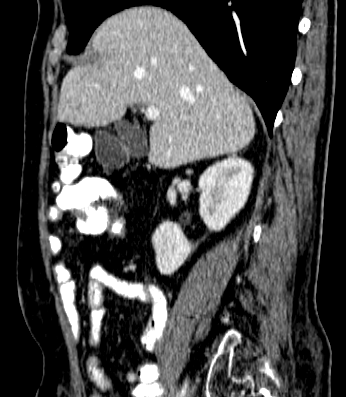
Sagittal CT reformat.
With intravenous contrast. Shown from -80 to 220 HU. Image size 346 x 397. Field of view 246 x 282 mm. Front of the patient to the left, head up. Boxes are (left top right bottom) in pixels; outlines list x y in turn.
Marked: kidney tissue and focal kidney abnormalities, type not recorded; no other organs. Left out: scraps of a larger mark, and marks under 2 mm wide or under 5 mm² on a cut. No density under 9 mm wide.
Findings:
Right kidney tissue: in two parts, outline (165 222 169 222 171 224 176 222 179 224 189 244 194 250 188 256 185 262 172 272 160 272 158 269 156 252 153 247 153 233 157 226) and outline (229 156 240 156 253 165 254 175 250 183 249 194 246 197 244 206 241 211 231 219 224 228 208 228 205 220 200 213 201 191 199 182 201 176 206 171).
No focal abnormality is marked in the right kidney on this image.